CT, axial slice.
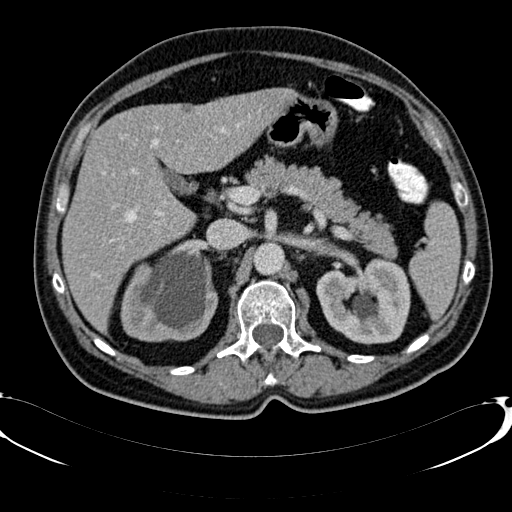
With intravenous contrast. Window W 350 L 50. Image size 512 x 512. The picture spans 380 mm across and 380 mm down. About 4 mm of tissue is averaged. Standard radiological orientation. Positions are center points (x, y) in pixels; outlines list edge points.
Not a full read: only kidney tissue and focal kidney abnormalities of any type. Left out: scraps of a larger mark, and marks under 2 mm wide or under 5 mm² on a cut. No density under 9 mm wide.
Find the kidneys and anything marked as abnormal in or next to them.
Right kidney tissue: outline (144, 263) (150, 266) (151, 272) (150, 282) (148, 283) (146, 291) (144, 292) (144, 301) (150, 305) (156, 317) (164, 326) (171, 328) (179, 328) (196, 324) (200, 321) (205, 312) (207, 290) (216, 294) (218, 298) (218, 306) (207, 329) (200, 337) (196, 339) (190, 339) (187, 342) (176, 340) (164, 342) (146, 342) (145, 340) (145, 341) (127, 334) (123, 319) (121, 318) (124, 294) (127, 290) (128, 284) (131, 281) (133, 274) (135, 273) (135, 269) (140, 264). Left kidney tissue: outline (375, 259) (392, 261) (393, 263) (399, 265) (403, 269) (404, 273) (407, 276) (408, 285) (410, 286) (411, 305) (410, 311) (408, 312) (406, 326) (404, 327) (402, 335) (397, 340) (380, 344) (362, 344) (361, 342) (350, 340) (344, 334) (342, 334) (340, 331) (335, 330) (330, 325) (325, 315) (323, 314) (321, 303) (319, 302) (318, 295) (316, 293) (316, 286) (318, 285) (319, 279) (327, 272) (331, 271) (341, 272) (347, 278) (356, 278) (360, 275) (363, 276) (365, 274) (366, 265).
No focal abnormality is marked in either kidney on this image.